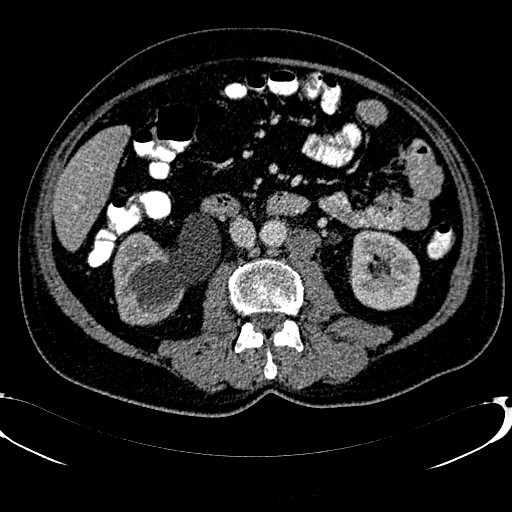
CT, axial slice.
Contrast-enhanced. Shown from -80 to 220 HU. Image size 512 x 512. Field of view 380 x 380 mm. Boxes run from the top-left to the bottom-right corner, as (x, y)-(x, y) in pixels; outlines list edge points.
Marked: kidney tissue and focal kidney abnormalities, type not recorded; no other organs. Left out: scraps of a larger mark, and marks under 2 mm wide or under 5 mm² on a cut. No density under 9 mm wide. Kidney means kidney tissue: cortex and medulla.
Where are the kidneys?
Right kidney (110, 232)-(183, 326), at the level of its lower pole. Left kidney (348, 229)-(422, 312), at the level of its lower pole.
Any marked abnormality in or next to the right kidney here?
No. No focal abnormality is marked in the right kidney on this image.
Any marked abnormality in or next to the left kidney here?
No. The left kidney shows no marked focal abnormality here.